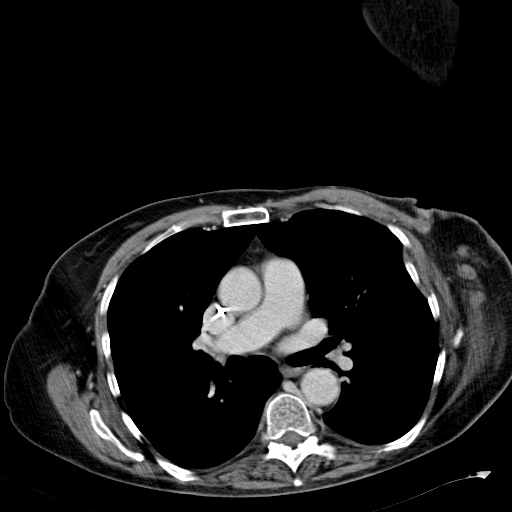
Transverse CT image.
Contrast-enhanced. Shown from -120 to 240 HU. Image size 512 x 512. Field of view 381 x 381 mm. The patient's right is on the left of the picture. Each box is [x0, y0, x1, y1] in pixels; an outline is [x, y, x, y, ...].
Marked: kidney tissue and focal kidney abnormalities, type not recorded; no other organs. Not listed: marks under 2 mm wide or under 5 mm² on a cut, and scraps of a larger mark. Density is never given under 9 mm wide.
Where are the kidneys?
No kidney is on this slice, which lies about 11 cm above the level of the kidneys.
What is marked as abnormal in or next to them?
None.